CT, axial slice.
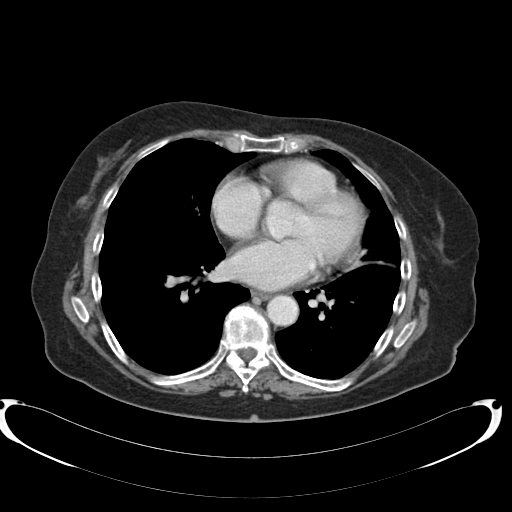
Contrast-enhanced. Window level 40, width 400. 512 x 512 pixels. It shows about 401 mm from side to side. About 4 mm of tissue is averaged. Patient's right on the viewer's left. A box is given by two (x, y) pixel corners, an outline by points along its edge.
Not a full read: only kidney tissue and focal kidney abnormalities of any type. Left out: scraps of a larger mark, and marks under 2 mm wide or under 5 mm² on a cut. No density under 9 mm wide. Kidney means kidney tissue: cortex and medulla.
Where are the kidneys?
No kidney is on this slice, which lies roughly 9 cm above the level of the kidneys.
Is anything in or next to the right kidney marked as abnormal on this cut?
No.
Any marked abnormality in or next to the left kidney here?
No.